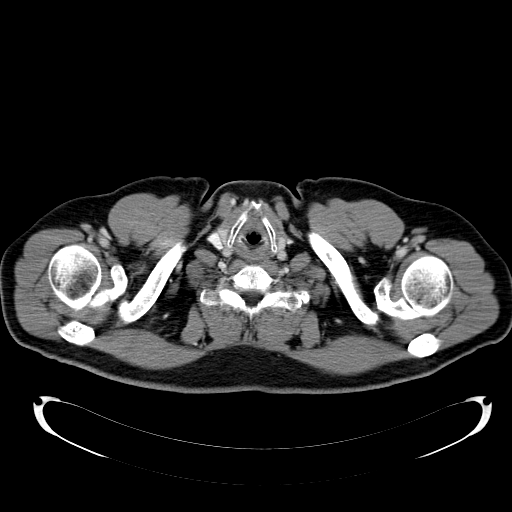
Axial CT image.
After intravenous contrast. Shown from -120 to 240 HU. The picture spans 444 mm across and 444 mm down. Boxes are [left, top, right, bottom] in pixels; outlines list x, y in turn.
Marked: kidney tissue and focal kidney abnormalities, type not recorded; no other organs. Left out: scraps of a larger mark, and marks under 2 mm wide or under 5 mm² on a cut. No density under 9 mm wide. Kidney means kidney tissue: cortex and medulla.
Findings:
This slice is roughly 30 cm above the level of the kidneys and shows no kidney.